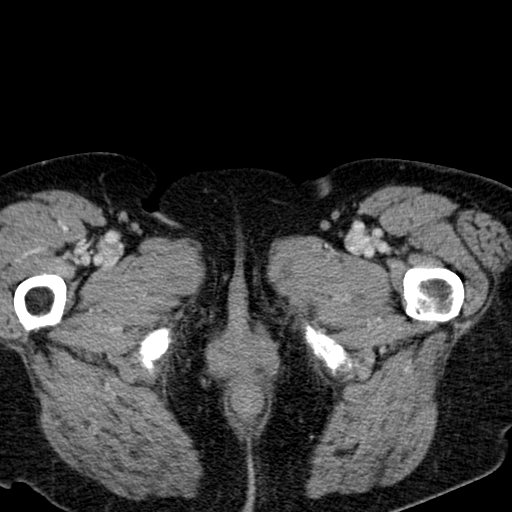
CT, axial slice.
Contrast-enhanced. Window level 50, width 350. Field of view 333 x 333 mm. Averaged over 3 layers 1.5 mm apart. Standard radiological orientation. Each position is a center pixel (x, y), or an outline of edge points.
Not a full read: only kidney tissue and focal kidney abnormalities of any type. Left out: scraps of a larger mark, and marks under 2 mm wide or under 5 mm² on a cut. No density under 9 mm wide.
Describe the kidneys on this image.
This slice is roughly 22 cm below the level of the kidneys and shows no kidney.